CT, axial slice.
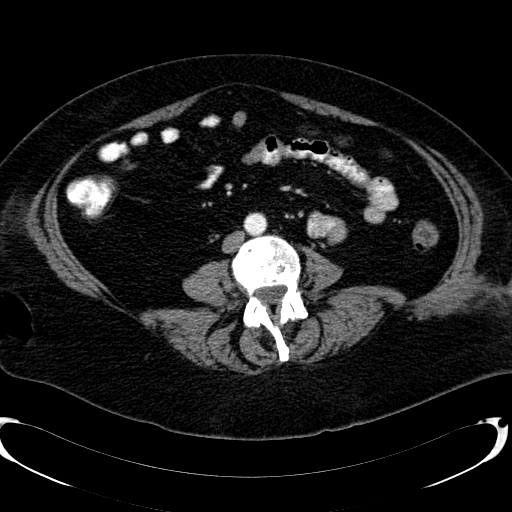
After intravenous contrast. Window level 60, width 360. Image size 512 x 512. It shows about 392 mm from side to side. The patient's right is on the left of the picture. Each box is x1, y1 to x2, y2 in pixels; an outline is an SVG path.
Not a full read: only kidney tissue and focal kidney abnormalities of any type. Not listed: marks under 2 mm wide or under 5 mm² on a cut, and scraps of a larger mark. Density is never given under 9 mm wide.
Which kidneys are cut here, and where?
No kidney is on this slice, which lies less than 3 cm below the level of the kidneys.
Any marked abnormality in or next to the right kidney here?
No.
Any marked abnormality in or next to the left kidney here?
No.